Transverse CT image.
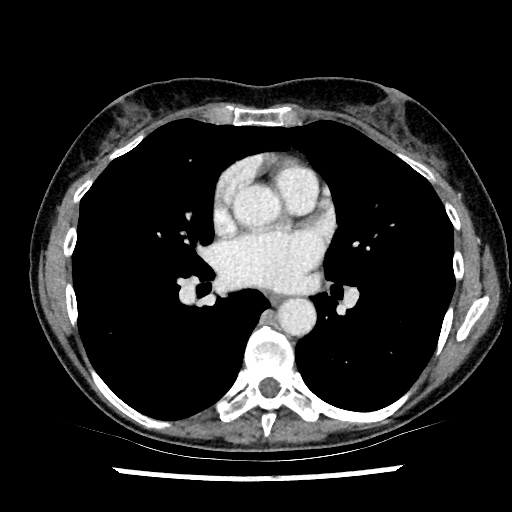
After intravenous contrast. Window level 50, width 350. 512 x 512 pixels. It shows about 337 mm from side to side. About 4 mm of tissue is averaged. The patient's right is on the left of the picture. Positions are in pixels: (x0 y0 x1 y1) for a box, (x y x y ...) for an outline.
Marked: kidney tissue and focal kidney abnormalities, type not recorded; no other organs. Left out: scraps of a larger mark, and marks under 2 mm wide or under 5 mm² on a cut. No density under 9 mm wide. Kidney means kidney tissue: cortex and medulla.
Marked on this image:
This slice is roughly 12 cm above the level of the kidneys and shows no kidney.